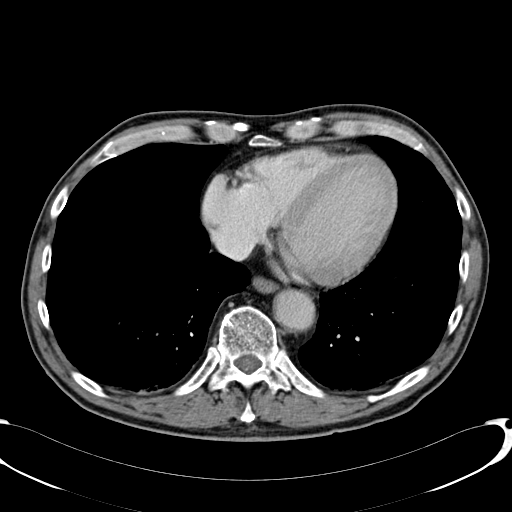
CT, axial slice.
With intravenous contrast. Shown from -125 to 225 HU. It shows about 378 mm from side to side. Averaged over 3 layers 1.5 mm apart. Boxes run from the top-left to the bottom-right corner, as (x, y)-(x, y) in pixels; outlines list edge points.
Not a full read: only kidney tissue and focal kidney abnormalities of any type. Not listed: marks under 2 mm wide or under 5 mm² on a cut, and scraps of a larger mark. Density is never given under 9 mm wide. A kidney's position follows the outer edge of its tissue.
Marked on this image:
The slice lies above the level of the kidneys, by roughly 8 cm; no kidney tissue is cut.